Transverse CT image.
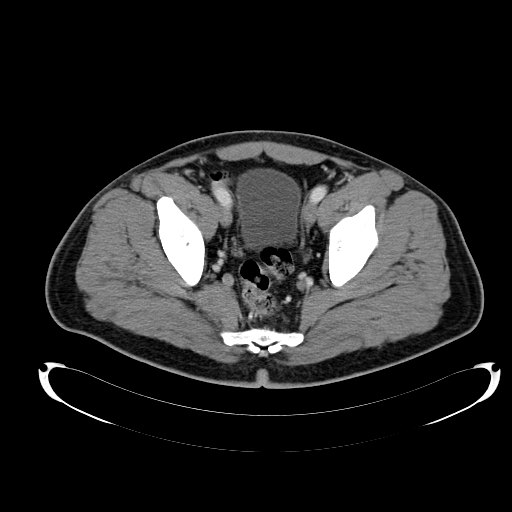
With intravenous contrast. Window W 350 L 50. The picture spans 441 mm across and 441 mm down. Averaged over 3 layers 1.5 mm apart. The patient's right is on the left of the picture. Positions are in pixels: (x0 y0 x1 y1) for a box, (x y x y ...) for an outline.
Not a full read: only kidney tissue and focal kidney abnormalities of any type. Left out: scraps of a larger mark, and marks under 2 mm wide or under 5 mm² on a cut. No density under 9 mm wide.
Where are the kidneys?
The slice lies below the level of the kidneys, by roughly 13 cm; no kidney tissue is cut.
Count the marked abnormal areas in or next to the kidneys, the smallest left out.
None.